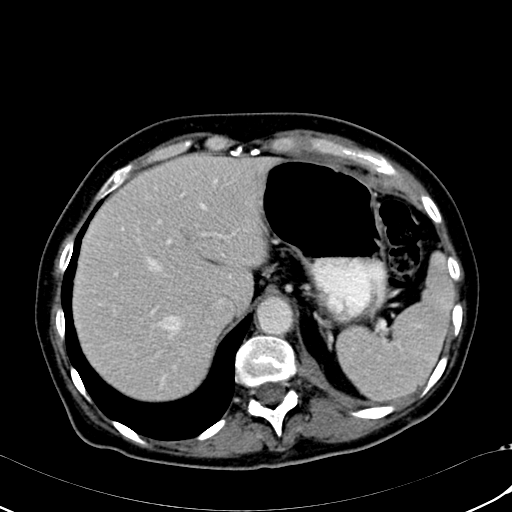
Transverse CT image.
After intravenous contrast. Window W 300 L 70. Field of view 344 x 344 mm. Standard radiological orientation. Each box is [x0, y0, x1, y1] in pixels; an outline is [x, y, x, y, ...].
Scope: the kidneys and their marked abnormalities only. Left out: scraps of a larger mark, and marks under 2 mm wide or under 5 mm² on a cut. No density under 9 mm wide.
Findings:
This slice is less than 3 cm above the level of the kidneys and shows no kidney.